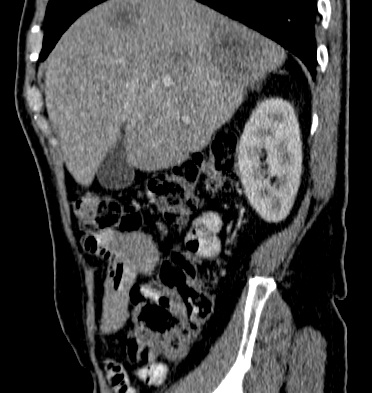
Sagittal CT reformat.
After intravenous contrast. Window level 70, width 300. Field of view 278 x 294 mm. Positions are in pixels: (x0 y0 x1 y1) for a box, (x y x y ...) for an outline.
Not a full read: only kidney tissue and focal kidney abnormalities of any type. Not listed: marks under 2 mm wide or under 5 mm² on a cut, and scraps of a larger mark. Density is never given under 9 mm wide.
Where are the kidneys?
Right kidney tissue: (237 96 305 225).
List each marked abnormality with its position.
The right kidney shows no marked focal lesion here.